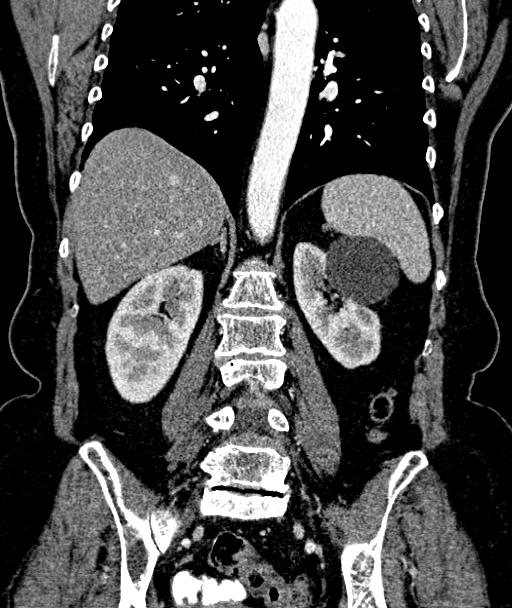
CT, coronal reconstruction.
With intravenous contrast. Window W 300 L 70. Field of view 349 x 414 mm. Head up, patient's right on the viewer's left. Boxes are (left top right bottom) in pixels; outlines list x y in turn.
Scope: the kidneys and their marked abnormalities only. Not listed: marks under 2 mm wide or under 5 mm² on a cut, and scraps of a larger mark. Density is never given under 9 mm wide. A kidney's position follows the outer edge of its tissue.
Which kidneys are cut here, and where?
Right kidney tissue: (104 262 206 406). Left kidney tissue: outline (300 242 312 244 323 252 328 251 326 263 327 280 324 282 327 285 322 288 322 292 329 307 335 311 338 311 343 304 344 298 348 298 353 300 358 305 367 305 377 315 381 326 381 345 380 352 373 362 365 366 357 367 355 369 347 369 333 358 312 330 310 324 302 313 298 304 298 298 295 294 293 280 294 252).
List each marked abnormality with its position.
Lesion of the left kidney, lateral part, 53 x 46 mm, outline (362 236 372 236 379 240 386 247 398 266 399 281 394 290 384 299 360 306 352 300 341 296 332 286 327 279 326 262 330 246 336 240 343 237); mean about 10 HU, near water density.
No focal abnormality is marked in the right kidney on this image.